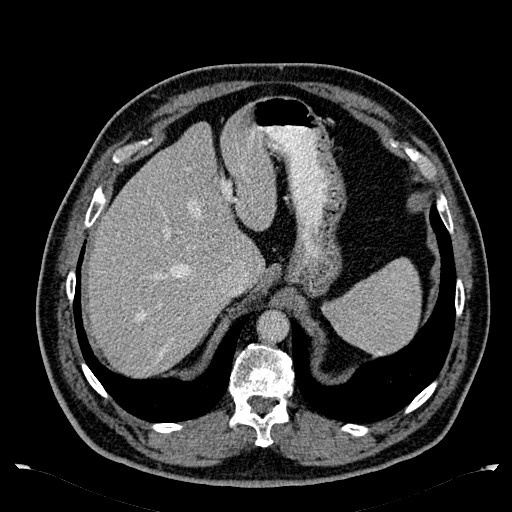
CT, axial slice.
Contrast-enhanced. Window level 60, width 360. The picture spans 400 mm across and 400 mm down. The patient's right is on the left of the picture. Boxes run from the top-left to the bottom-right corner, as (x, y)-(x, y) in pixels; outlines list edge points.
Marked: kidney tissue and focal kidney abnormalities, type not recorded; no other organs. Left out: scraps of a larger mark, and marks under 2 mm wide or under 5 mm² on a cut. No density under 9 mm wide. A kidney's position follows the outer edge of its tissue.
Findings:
This slice is less than 3 cm above the level of the kidneys and shows no kidney.